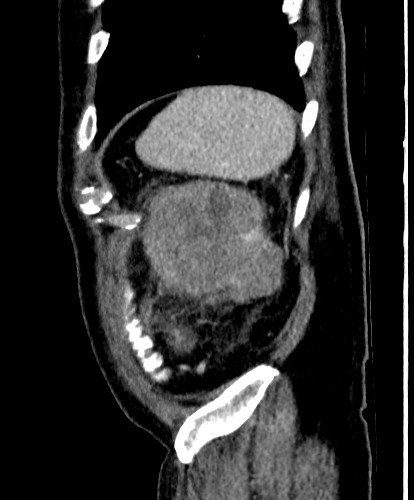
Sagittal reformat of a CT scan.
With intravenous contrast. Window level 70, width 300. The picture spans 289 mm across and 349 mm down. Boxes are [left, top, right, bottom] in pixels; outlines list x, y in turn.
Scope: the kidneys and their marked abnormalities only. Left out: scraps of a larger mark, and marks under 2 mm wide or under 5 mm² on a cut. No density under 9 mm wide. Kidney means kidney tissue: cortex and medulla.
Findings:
On the left, this cut meets only the focal abnormality; it joins the kidney tissue on other slices.
- The left kidney has a focal abnormality of 107 x 92 mm, outline [197, 180, 213, 180, 228, 183, 235, 187, 243, 188, 252, 193, 256, 198, 261, 201, 265, 217, 263, 222, 271, 234, 269, 237, 275, 242, 278, 242, 283, 250, 283, 281, 272, 292, 246, 301, 208, 301, 200, 298, 193, 299, 188, 297, 166, 295, 158, 288, 149, 259, 143, 250, 145, 233, 149, 227, 150, 217, 152, 214, 156, 193, 177, 184, 193, 182]; average density 60 HU.
- The left kidney has a focal abnormality of 14 x 13 mm, at [170, 335, 192, 354].